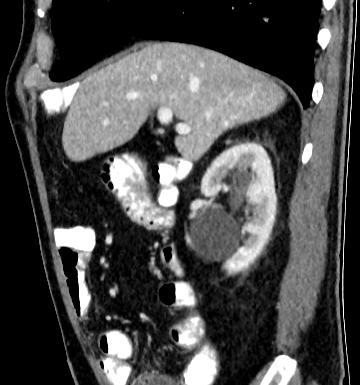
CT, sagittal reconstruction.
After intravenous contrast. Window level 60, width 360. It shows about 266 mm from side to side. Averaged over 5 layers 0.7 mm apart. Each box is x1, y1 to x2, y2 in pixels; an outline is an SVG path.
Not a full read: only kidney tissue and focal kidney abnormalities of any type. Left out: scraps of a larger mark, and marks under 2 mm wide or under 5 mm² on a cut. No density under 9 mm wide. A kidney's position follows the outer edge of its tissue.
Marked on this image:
Right kidney x1=199 y1=140 x2=279 y2=275.
No focal abnormality is marked in the right kidney on this image.